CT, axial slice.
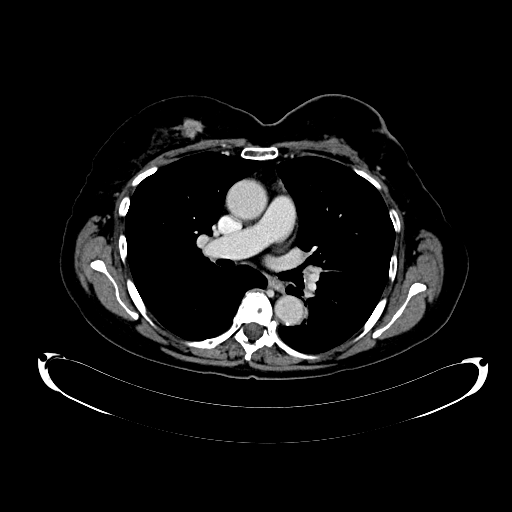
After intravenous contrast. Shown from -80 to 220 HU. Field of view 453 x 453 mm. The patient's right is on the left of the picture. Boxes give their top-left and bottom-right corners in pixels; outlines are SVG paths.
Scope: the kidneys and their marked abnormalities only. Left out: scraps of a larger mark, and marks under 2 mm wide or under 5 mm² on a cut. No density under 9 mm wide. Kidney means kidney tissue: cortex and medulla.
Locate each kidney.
No kidney is on this slice, which lies roughly 15 cm above the level of the kidneys.
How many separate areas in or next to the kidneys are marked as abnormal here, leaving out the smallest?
None.